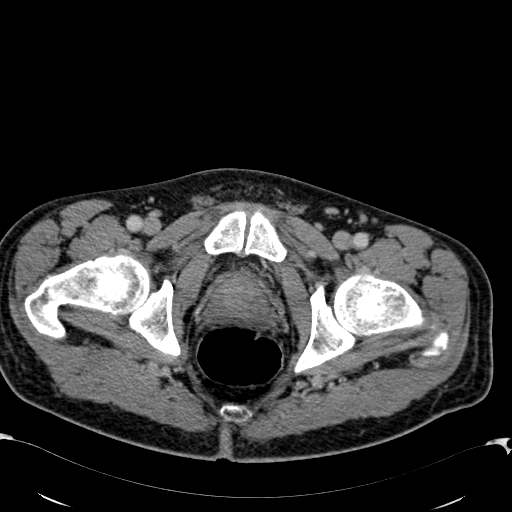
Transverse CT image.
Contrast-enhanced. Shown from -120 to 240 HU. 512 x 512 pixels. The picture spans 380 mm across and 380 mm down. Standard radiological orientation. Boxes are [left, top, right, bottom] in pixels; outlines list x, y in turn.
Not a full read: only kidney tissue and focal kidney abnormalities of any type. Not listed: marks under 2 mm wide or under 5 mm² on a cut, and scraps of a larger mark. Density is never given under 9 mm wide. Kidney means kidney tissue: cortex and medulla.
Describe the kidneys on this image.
This slice is roughly 12 cm below the level of the kidneys and shows no kidney.